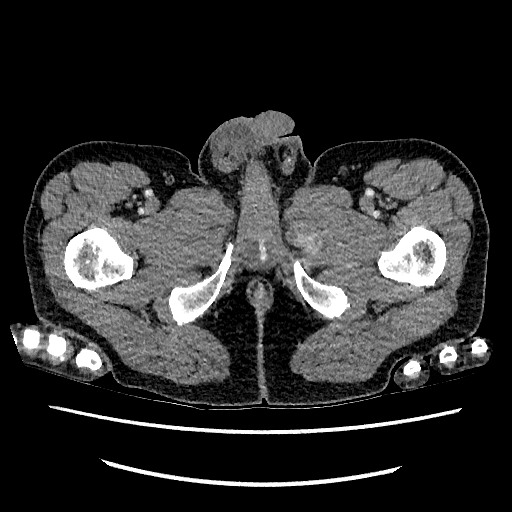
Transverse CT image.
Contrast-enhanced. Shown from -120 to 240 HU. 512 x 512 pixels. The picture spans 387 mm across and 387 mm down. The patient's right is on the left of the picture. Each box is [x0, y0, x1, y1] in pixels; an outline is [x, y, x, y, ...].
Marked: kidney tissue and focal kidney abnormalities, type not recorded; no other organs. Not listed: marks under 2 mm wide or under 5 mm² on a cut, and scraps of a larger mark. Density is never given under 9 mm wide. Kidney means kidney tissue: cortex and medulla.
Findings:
The slice lies below the level of the kidney, by about 24 cm; no kidney tissue is cut.